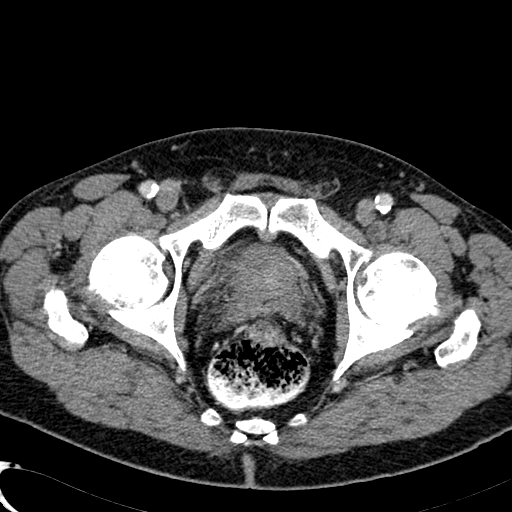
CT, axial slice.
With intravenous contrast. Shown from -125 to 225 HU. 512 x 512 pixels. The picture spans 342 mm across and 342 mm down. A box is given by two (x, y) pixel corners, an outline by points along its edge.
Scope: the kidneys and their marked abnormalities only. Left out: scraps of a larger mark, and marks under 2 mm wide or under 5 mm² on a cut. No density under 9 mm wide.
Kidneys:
The slice lies below the level of the kidneys, by roughly 15 cm; no kidney tissue is cut.